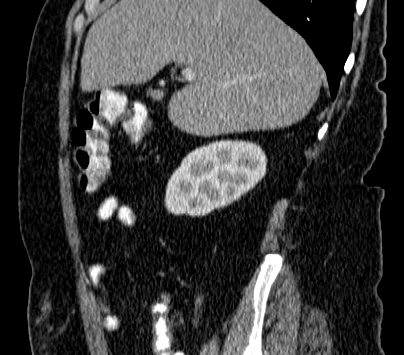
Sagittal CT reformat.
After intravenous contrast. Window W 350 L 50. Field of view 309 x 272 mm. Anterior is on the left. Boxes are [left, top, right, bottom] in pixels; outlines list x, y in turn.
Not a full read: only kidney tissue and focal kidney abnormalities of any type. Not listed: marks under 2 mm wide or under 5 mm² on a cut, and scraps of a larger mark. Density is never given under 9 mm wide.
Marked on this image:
Right kidney [161, 137, 269, 218].
No focal abnormality is recorded in the right kidney on this cut.